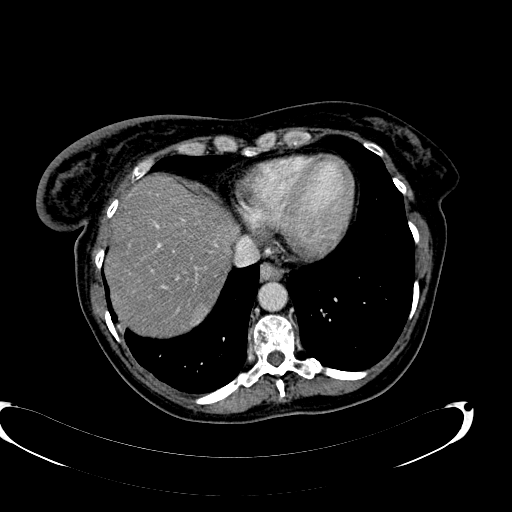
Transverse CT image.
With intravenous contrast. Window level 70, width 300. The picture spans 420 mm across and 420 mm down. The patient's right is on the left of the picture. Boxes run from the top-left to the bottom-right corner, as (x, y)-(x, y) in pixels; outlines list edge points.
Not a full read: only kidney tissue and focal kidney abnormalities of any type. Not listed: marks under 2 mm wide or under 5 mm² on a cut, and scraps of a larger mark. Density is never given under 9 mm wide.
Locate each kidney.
No kidney is on this slice, which lies about 5 cm above the level of the kidneys.
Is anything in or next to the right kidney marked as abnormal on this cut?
No.
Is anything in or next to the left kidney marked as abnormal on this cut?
No.